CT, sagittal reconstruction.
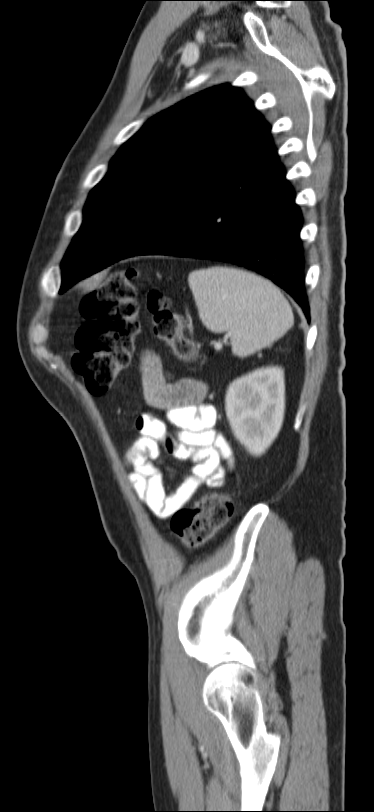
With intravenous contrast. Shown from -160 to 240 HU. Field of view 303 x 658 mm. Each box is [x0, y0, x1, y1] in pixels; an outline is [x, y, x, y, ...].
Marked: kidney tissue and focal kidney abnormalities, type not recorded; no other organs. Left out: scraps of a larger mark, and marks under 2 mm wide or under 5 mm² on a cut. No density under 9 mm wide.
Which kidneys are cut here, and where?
Left kidney tissue: outline [265, 368, 280, 368, 283, 372, 285, 384, 285, 409, 281, 430, 275, 441, 266, 452, 255, 456, 250, 454, 234, 436, 225, 412, 225, 397, 230, 385, 235, 380, 259, 369].
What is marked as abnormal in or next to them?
No focal abnormality is marked in the left kidney on this image.